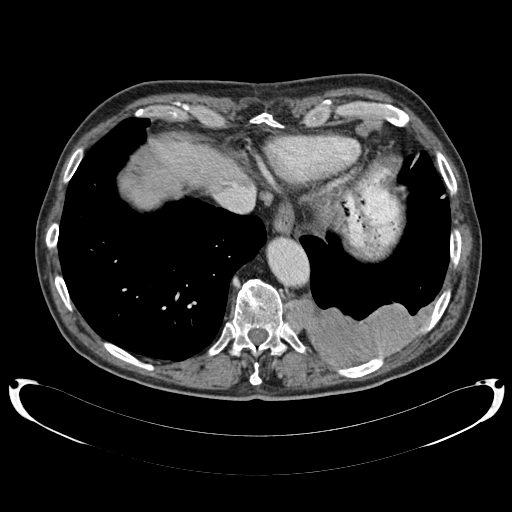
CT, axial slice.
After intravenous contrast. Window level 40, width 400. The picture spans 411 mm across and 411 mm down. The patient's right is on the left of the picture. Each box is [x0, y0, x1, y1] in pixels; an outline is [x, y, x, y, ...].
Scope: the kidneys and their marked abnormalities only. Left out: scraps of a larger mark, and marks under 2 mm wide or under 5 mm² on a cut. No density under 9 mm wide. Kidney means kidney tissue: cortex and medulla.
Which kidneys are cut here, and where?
The slice lies above the level of the kidneys, by roughly 5 cm; no kidney tissue is cut.
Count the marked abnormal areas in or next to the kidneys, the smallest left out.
None.